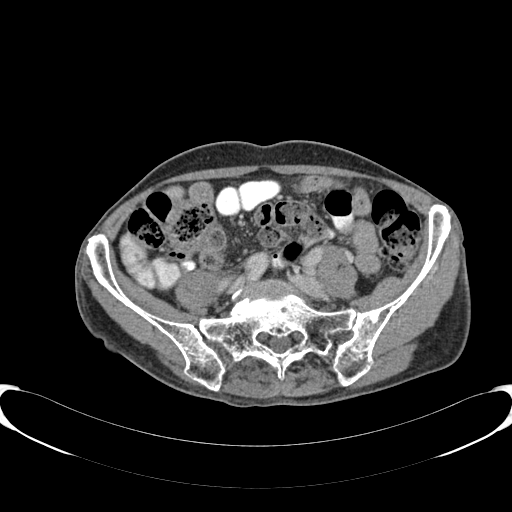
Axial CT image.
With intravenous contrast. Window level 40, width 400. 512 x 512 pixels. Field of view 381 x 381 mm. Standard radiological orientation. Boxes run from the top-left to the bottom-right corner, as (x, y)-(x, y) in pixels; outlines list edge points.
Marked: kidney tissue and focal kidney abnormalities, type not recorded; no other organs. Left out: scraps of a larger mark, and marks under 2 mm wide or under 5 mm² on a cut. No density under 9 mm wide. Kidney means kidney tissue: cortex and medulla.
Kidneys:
No kidney is on this slice, which lies about 3 cm below the level of the kidneys.